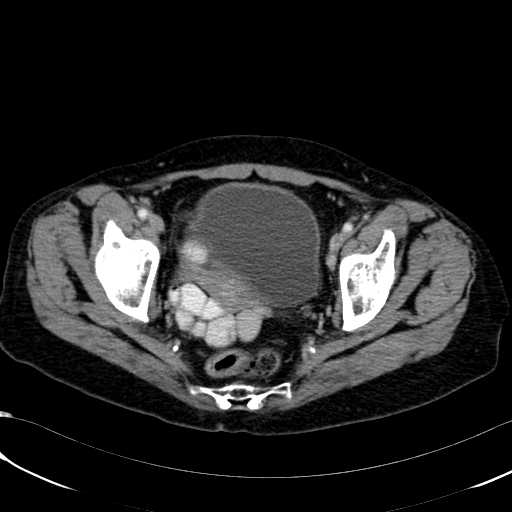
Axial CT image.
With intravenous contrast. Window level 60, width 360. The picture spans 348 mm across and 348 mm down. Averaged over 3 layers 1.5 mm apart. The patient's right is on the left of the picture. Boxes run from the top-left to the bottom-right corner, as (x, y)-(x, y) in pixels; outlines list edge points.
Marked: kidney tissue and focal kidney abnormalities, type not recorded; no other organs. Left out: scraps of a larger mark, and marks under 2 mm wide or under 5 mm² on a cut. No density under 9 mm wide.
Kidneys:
The slice lies below the level of the kidneys, by roughly 13 cm; no kidney tissue is cut.